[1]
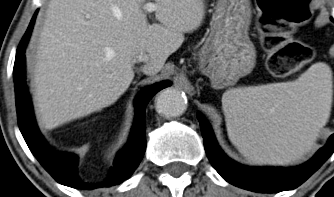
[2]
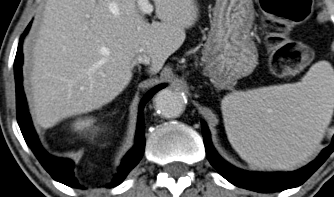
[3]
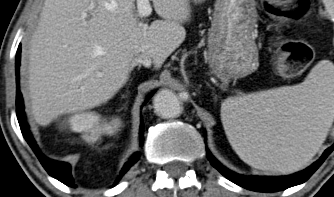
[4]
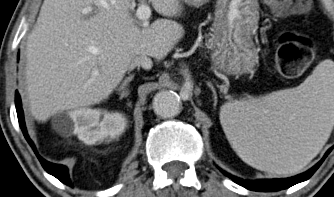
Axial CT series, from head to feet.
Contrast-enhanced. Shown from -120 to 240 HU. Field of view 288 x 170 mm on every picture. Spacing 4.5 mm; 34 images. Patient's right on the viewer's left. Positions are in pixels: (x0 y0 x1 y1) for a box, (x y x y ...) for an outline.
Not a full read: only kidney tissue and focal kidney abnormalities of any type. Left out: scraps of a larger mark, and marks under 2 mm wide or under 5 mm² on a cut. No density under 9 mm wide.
The right kidney comes into view on image 2. On image 4, right kidney outline (79 109 100 109 104 111 120 113 127 120 126 132 120 138 109 140 103 144 81 144 74 137 70 136 74 130 74 123 68 115 68 112 75 112). The right kidney has a lesion of 7 mm, on image 4 at (98 113 105 123). A further lesion on the right goes on past image 4.
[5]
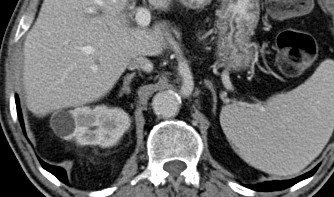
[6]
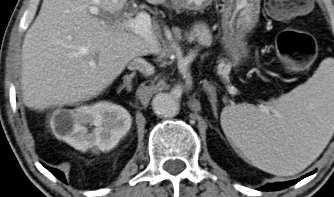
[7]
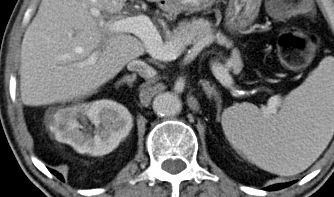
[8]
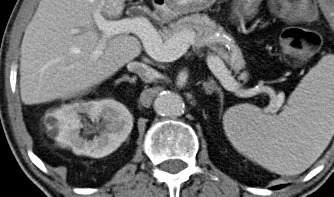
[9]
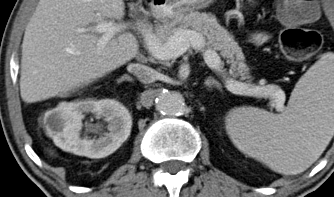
On image 6, right kidney outline (96 102 113 102 119 106 124 107 132 118 132 127 123 142 119 143 115 148 107 152 100 152 92 147 83 151 76 150 69 145 62 143 55 137 47 124 48 115 52 111 63 108 53 118 53 122 56 132 59 135 65 136 72 131 75 124 72 113 69 108 82 107). 5 mm lesion of the right kidney, seen on image 5, (105 133 110 140). Right renal lesion, on image 5 at (89 104 96 111); under 5 mm on this cut. A further lesion on the right goes on past image 9.
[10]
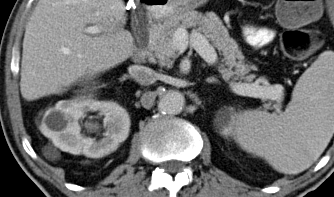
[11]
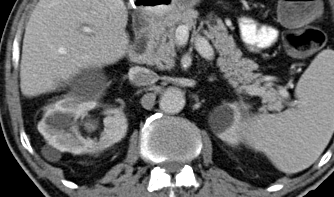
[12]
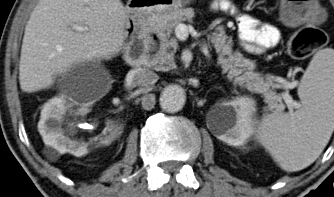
The left kidney comes into view on image 10. On image 12, left kidney outline (245 94 254 98 257 103 255 126 252 136 245 147 235 148 218 141 212 135 221 135 225 133 236 122 235 110 229 105 217 103 228 96 239 96). The right kidney has a lesion of 24 mm, on images 3 to 12, widest on image 5 at (50 108 77 137); average density 5 HU, close to water in density, hypodense to the adjacent parenchyma (95 HU). A further lesion on the right goes on past image 12. The left kidney shows a lesion that goes on past image 12.
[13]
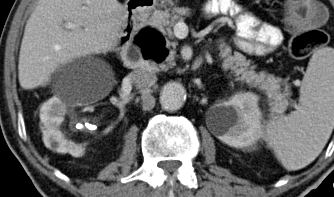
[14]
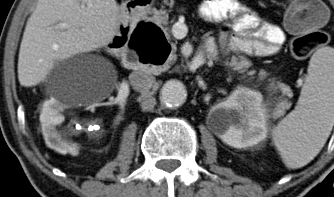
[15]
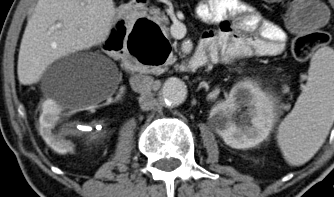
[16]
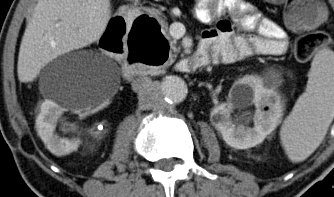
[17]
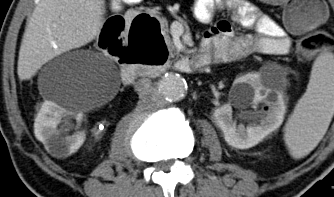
Image 16: left kidney outline (250 73 262 73 264 77 264 86 266 88 272 89 280 87 280 91 286 97 287 110 282 121 273 132 262 143 260 143 257 146 258 147 253 147 249 149 235 149 227 146 219 137 216 130 211 126 210 110 216 103 225 100 226 101 230 95 232 104 234 106 232 110 233 113 231 115 233 123 240 123 248 128 253 127 253 115 256 110 256 108 252 105 254 98 254 91 246 84 238 84 230 89 234 80). The right kidney has a lesion of 6 mm, on image 13 at (39 121 47 129). Lesion of the right kidney, 19 mm, on images 9 to 14, widest on image 11 at (40 143 62 163); average density 5 HU, close to water in density. The left kidney has a lesion of 29 mm, medial upper third, seen from image 10 to 16; on image 13 it is at (205 104 239 137); mean about 0 HU, near water density. A further lesion on the right goes on past image 17. A further lesion on the left goes on past image 17.
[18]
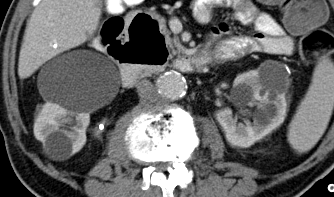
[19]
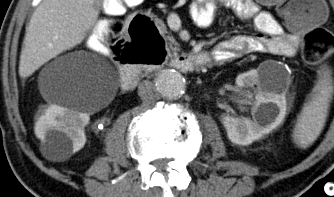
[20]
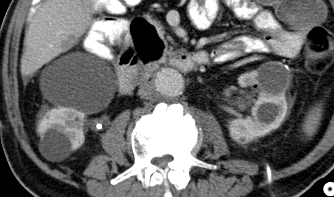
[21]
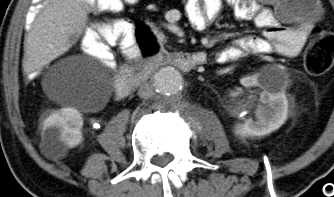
Image 20: right kidney outline (51 105 67 106 87 113 84 127 84 141 82 145 72 152 71 143 67 137 53 128 48 130 43 137 39 136 38 120 45 112 50 109) and left kidney outline (255 71 255 79 269 96 277 95 287 89 286 122 284 122 284 125 282 124 276 130 260 139 246 142 246 138 244 136 241 137 236 141 231 135 229 121 252 118 254 115 254 107 256 104 258 94 257 87 257 91 251 87 241 87 238 84 238 80 241 76). 25 mm lesion of the left kidney, anterior middle third, on images 15 to 19, widest on image 17 at (228 81 255 111); about 5 HU inside, close to water in density. Lesion of the right kidney, seen on image 20, (74 116 81 122); under 5 mm on this cut. The left kidney has a lesion of 6 mm, posteromedial middle third, seen on image 20, (238 135 247 144). A further lesion on the right goes on past image 21. A further lesion on the left goes on past image 21.
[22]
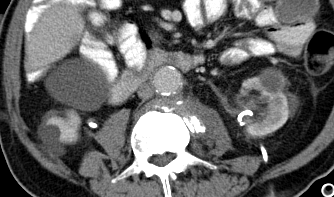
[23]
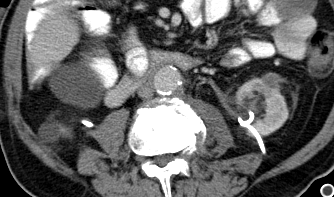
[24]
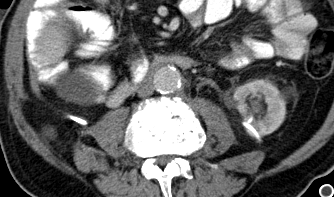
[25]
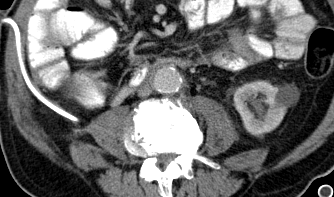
Image 24: left kidney outline (250 79 264 79 273 82 279 88 283 89 281 93 281 97 283 99 287 99 286 121 274 133 262 139 251 139 247 135 243 126 243 118 246 115 252 115 257 122 259 122 265 117 267 105 263 97 251 97 247 101 249 105 249 112 245 115 240 115 238 113 238 109 236 108 237 102 234 100 233 97 235 88). Lesion of the left kidney, anterolateral part, at the junction of the lower third and middle third, 56 mm, on images 16 to 23, widest on image 18 at outline (266 60 273 60 284 64 288 70 291 84 286 91 281 93 273 101 273 103 277 108 277 113 265 125 258 123 254 116 260 108 264 107 270 101 265 94 261 96 259 92 261 86 258 78 258 69 260 65); attenuation near 15 HU, close to water in density. The right kidney has a lesion of 45 mm, on images 16 to 24, widest on image 21 at outline (45 109 50 110 45 116 43 121 42 134 42 135 44 133 47 129 47 127 58 128 61 131 62 139 69 147 68 156 64 159 50 160 46 158 40 151 39 148 40 138 36 135 36 130 38 128 38 120 40 114); about 10 HU inside, close to water in density. The right kidney has a lesion of 72 mm, on images 10 to 25, widest on image 17 at outline (80 49 95 50 110 57 119 69 120 86 116 96 100 108 83 112 71 112 64 110 51 102 46 101 41 96 38 89 38 75 39 71 57 56 69 51); average density 15 HU, near water density. A further lesion on the left goes on past image 25. Right kidney: last seen on image 23.
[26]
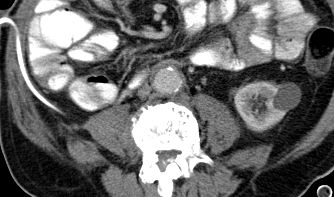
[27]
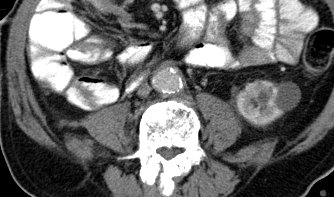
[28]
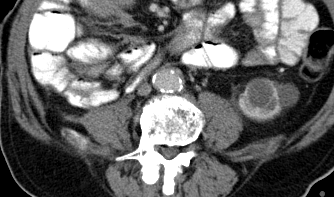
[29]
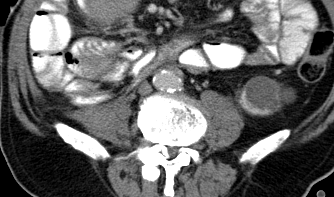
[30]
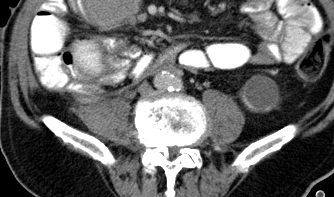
Image 26: left kidney outline (253 81 268 81 276 85 280 84 273 98 273 106 276 109 287 110 286 115 277 124 269 129 259 132 252 131 246 126 242 121 235 106 235 95 237 91 244 84). 16 mm lesion of the left kidney, medial lower third, on images 23 to 27, widest on image 24 at (224 89 238 109); mean about 20 HU, close to water in density. A further lesion on the left goes on past image 30. Left kidney: last seen on image 30.
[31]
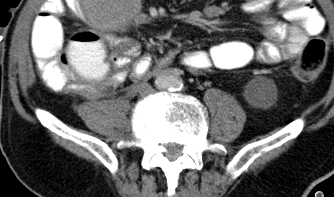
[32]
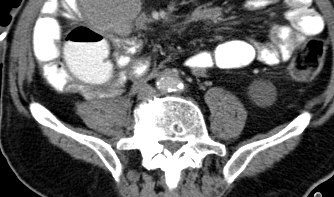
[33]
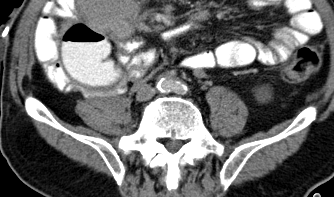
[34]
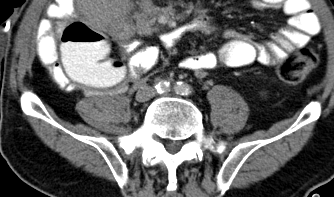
Lesion of the left kidney, anterolateral lower third, 45 mm, seen from image 24 to 34; on image 29 it is at outline (257 76 268 77 277 82 280 92 280 89 283 87 292 87 295 90 296 100 293 103 281 105 280 100 278 99 276 111 267 111 252 108 247 103 245 98 245 84 251 78); average density 15 HU, darker than the nearby kidney tissue (about 50 HU).
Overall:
The right kidney has about 130 mL of tissue and nine marked lesions seen on these images.
The left kidney measures about 10 cm from pole to pole (tissue volume about 110 mL), with six marked lesions seen on these images.